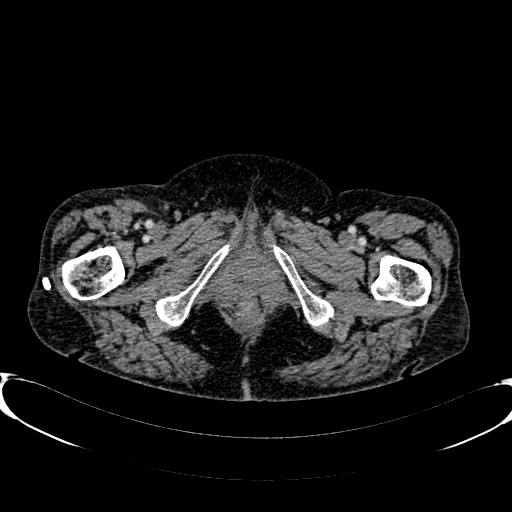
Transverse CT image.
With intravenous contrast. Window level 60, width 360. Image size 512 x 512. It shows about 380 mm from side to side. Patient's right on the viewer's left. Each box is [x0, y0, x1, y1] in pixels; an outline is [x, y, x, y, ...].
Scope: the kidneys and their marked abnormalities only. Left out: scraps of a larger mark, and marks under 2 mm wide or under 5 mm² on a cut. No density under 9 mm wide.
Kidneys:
No kidney is on this slice, which lies about 18 cm below the level of the kidney.